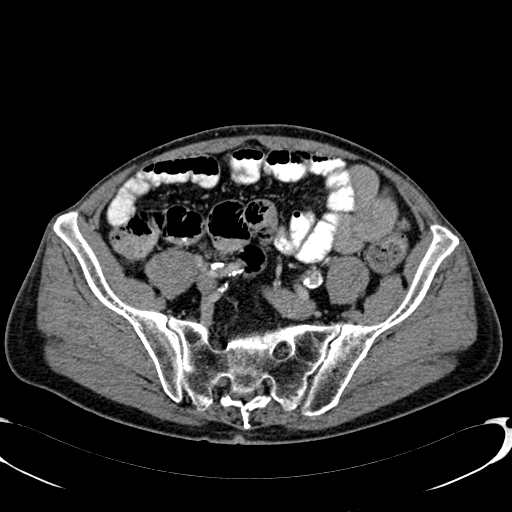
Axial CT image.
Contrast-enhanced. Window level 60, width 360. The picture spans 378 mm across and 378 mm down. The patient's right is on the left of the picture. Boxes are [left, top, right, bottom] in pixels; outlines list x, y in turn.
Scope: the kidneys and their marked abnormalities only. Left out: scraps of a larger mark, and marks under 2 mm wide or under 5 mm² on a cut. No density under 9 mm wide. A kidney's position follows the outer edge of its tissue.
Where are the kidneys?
No kidney is on this slice, which lies about 5 cm below the level of the kidneys.
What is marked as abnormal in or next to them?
None.